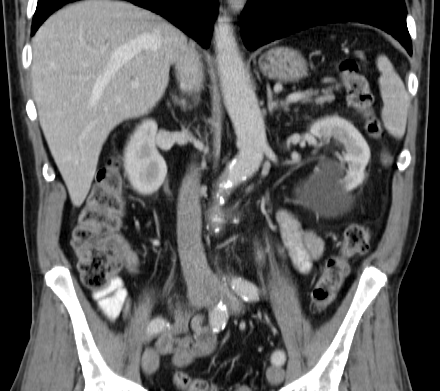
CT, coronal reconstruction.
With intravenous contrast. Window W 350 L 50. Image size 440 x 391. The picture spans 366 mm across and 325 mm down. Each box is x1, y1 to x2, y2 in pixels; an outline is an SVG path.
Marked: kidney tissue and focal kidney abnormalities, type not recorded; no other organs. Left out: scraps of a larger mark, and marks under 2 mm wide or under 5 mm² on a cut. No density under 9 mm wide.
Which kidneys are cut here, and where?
Right kidney x1=122 y1=118 x2=169 y2=195. Left kidney tissue: outline M323 117H341L350 122L359 131L370 150V159L366 169L365 178L351 192L346 189L345 184L342 179L344 177L345 172L343 164L347 160L345 158V154L343 151V145L335 139H320L314 136L310 131V127L316 121Z.
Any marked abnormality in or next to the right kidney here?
No. No focal abnormality is recorded in the right kidney on this cut.
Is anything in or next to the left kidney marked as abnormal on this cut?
Yes. Left renal focal abnormality, at x1=282 y1=145 x2=288 y2=152; only its edge is cut here. The left kidney has a focal abnormality of 52 x 50 mm, outline M324 157L335 159L344 167L345 172L342 179L347 189L355 199L353 209L339 218H321L315 216L306 209L299 207L293 203L295 187L320 168L321 167L319 165V159Z; mean about 5 HU, near water density.